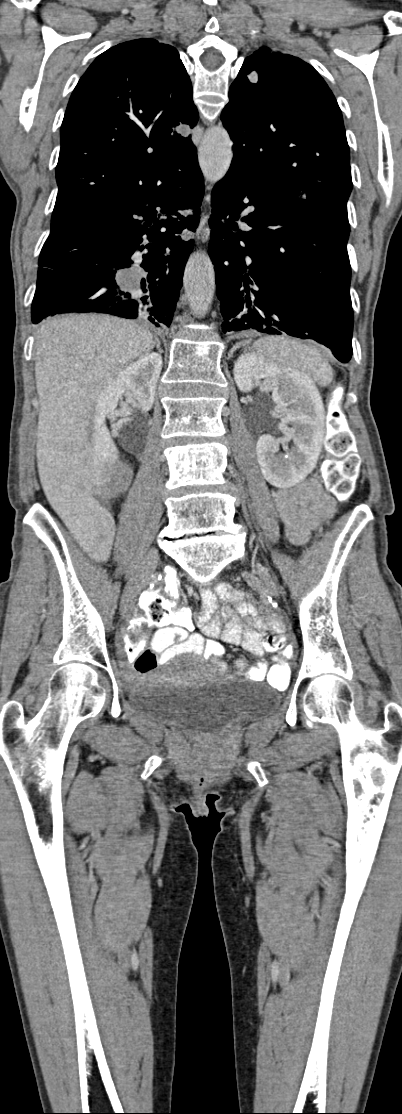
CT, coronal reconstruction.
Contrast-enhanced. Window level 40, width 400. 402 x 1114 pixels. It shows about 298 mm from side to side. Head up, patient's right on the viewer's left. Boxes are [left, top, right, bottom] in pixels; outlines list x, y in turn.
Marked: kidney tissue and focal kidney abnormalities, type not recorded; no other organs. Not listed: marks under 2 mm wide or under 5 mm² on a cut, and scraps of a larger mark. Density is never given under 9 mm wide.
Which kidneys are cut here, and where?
Right kidney tissue: outline [152, 353, 159, 355, 162, 359, 162, 369, 156, 383, 155, 401, 153, 403, 153, 406, 150, 409, 140, 410, 124, 396, 121, 398, 118, 402, 117, 408, 114, 411, 110, 412, 104, 419, 105, 428, 115, 443, 116, 455, 111, 459, 102, 459, 97, 456, 93, 451, 93, 435, 96, 429, 96, 416, 100, 407, 100, 393, 106, 383, 113, 380, 121, 371, 141, 357, 150, 355]. Left kidney tissue: outline [245, 355, 262, 360, 271, 361, 277, 367, 288, 368, 302, 374, 314, 385, 322, 399, 322, 404, 325, 408, 326, 416, 324, 424, 326, 434, 321, 450, 321, 455, 319, 457, 318, 462, 315, 464, 306, 478, 293, 487, 274, 487, 267, 481, 261, 469, 259, 456, 256, 453, 257, 441, 259, 438, 264, 434, 274, 434, 278, 438, 282, 446, 289, 448, 292, 444, 292, 429, 283, 419, 283, 413, 280, 408, 272, 400, 272, 384, 269, 380, 262, 380, 256, 387, 248, 392, 242, 392, 238, 389, 234, 380, 235, 363].
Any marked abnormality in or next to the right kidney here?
No. No lesion is recorded in the right kidney on this cut.
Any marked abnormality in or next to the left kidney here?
No. No lesion is recorded in the left kidney on this cut.